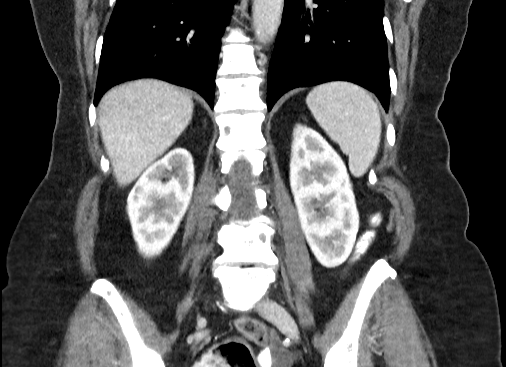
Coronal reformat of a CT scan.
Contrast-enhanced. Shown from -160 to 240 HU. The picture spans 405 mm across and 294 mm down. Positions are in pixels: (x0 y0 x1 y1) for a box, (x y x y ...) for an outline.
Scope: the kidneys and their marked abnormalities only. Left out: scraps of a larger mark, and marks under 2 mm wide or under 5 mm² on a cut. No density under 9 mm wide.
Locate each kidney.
Right kidney tissue: outline (175 148 186 149 193 159 195 172 193 194 188 209 169 243 159 254 154 256 147 256 139 251 137 247 137 242 133 236 131 221 127 214 128 194 146 169). Left kidney tissue: outline (298 124 316 130 335 150 346 167 354 194 359 219 359 226 355 243 350 251 348 258 343 263 334 268 323 266 313 254 302 230 297 206 290 185 292 142 294 140 294 132).
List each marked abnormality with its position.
The left kidney shows no marked abnormality here.